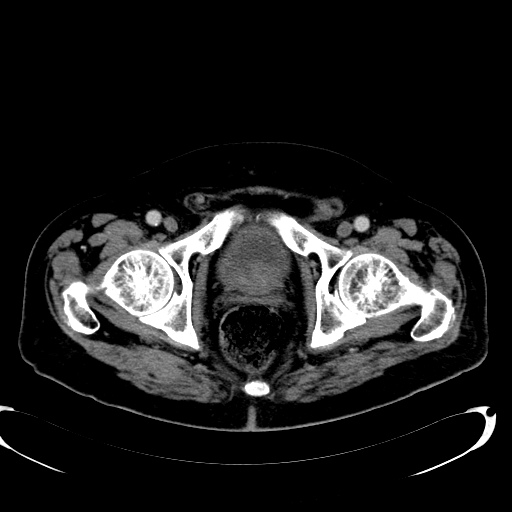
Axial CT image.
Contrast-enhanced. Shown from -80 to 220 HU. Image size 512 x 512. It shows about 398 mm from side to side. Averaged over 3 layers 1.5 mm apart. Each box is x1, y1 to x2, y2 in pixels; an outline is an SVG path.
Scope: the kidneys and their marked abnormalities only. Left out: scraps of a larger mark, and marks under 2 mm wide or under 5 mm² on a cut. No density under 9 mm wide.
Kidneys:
The slice lies below the level of the kidneys, by roughly 20 cm; no kidney tissue is cut.